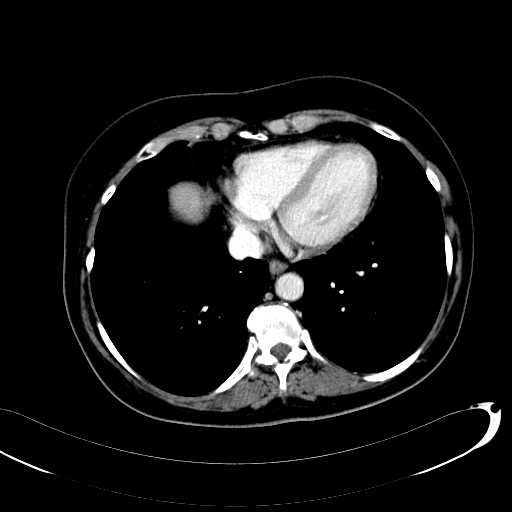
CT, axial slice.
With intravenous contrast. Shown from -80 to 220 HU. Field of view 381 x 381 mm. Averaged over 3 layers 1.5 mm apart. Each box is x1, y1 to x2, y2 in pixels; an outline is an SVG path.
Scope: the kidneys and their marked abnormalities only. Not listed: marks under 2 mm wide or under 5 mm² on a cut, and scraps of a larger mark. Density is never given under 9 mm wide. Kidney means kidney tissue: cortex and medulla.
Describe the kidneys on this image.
No kidney is on this slice, which lies about 9 cm above the level of the kidneys.